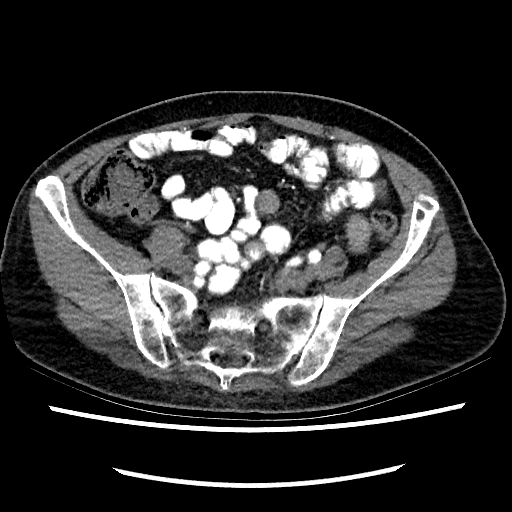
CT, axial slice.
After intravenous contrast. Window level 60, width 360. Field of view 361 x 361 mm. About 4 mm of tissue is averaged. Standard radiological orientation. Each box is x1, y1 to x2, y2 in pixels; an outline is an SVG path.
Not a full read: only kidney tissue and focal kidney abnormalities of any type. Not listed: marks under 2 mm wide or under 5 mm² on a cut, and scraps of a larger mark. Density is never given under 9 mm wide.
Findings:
The slice lies below the level of the kidneys, by about 4 cm; no kidney tissue is cut.